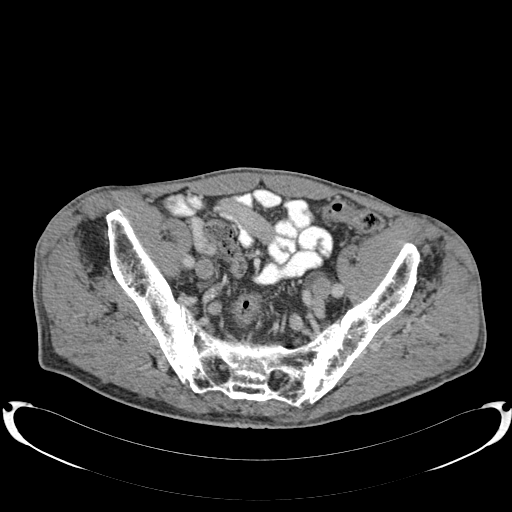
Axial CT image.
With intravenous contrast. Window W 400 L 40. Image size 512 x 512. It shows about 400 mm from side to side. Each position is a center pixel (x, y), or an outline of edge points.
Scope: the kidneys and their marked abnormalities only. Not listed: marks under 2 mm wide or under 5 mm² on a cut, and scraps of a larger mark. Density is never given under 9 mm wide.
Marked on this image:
This slice is roughly 9 cm below the level of the kidneys and shows no kidney.